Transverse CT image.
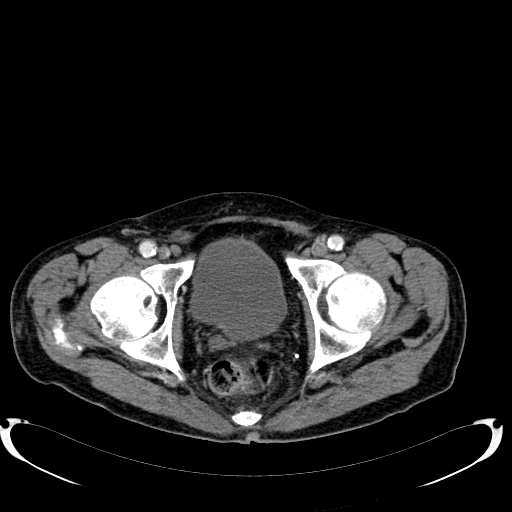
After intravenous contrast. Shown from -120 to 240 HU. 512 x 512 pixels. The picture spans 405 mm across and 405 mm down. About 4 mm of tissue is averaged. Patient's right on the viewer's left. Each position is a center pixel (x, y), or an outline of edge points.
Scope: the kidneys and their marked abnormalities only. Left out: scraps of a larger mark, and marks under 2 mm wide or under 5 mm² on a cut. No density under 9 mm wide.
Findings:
This slice is roughly 15 cm below the level of the kidney and shows no kidney.